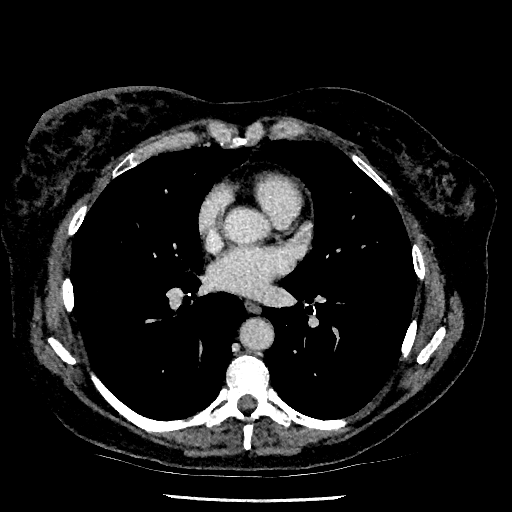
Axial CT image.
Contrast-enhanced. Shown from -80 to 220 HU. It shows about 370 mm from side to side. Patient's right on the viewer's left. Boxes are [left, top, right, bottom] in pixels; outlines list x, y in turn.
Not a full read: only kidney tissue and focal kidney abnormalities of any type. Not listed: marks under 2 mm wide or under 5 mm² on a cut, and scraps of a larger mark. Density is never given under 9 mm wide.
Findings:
No kidney is on this slice, which lies roughly 12 cm above the level of the kidneys.